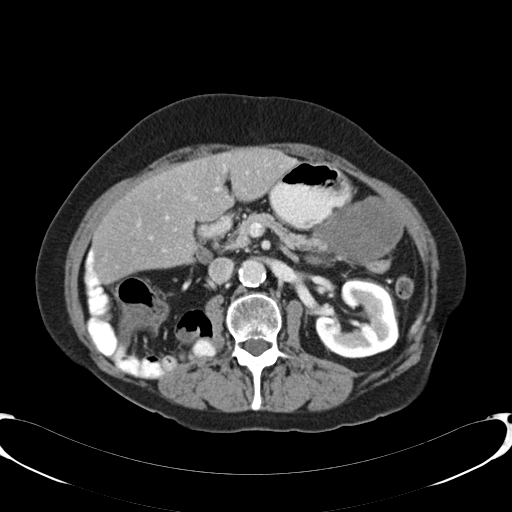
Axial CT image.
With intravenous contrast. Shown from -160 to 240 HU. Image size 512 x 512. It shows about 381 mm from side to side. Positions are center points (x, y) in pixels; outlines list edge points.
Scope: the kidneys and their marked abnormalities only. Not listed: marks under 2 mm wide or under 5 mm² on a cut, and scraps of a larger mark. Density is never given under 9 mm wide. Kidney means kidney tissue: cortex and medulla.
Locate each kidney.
The right kidney is absent. Left kidney tissue: outline (353, 280) (371, 282) (372, 284) (382, 286) (390, 294) (392, 305) (394, 306) (396, 322) (398, 323) (398, 340) (391, 348) (387, 349) (386, 351) (364, 357) (341, 356) (338, 353) (331, 351) (318, 336) (316, 328) (316, 321) (318, 317) (336, 318) (341, 330) (344, 332) (354, 331) (355, 329) (360, 328) (361, 325) (369, 324) (371, 322) (371, 314) (363, 306) (351, 306) (348, 305) (347, 302) (344, 300) (343, 286) (345, 282), at the level of its middle third.
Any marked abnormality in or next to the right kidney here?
No.
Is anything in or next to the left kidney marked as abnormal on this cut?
No. The left kidney shows no marked abnormality here.